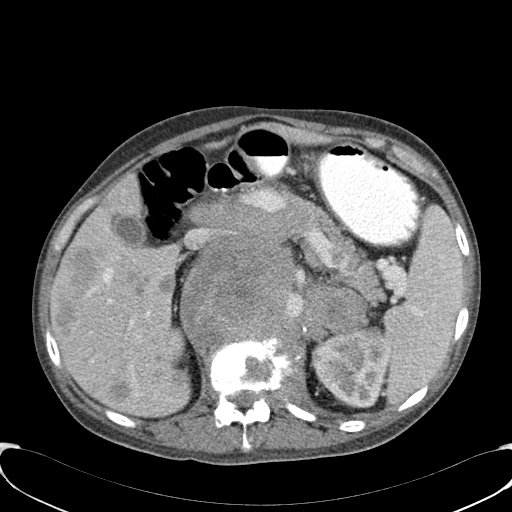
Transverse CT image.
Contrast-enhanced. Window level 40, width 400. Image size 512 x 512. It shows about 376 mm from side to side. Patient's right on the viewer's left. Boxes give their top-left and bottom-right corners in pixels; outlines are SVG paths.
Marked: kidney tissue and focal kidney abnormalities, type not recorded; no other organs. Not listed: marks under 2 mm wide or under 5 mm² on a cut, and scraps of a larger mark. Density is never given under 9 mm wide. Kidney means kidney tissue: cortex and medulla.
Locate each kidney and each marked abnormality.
Right kidney tissue: x1=170 y1=328 x2=186 y2=360; the slice crosses its upper pole. The left renal parenchyma is at x1=312 y1=328 x2=391 y2=409, cut through its upper pole.
The right kidney shows no marked abnormality here.